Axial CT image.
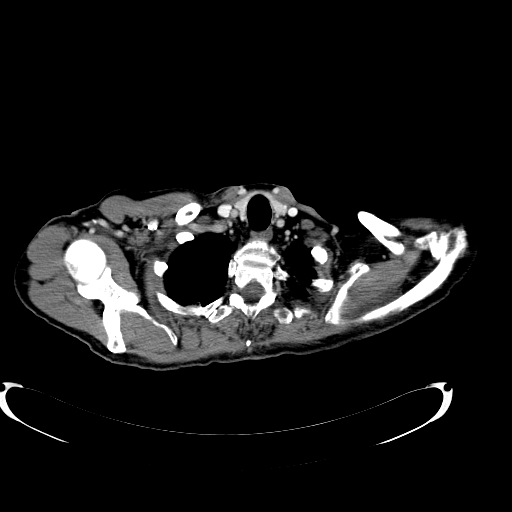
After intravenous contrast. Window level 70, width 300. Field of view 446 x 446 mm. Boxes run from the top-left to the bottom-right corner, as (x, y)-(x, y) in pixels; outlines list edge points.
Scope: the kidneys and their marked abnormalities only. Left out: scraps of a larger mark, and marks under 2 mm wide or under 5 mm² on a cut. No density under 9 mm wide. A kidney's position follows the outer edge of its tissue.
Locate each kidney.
No kidney is on this slice, which lies roughly 28 cm above the level of the kidneys.
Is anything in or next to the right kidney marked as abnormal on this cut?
No.
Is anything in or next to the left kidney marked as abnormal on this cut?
No.